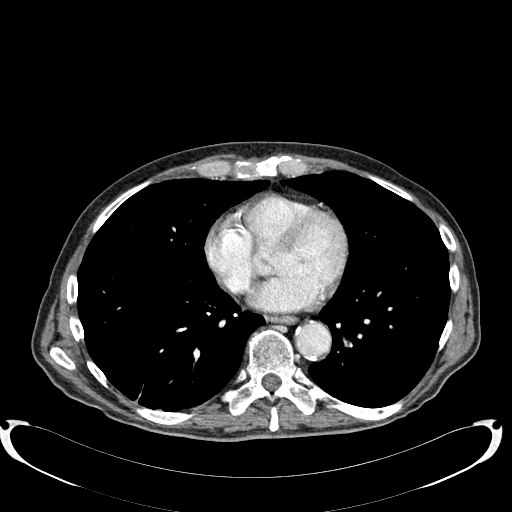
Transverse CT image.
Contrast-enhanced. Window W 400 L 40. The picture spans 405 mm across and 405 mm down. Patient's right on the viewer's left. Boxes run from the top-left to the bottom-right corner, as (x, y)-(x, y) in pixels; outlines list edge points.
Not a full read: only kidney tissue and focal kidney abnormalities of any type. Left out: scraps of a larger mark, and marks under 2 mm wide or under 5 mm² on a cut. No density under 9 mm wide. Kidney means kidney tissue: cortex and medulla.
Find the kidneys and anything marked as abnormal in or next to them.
This slice is roughly 12 cm above the level of the kidney and shows no kidney.